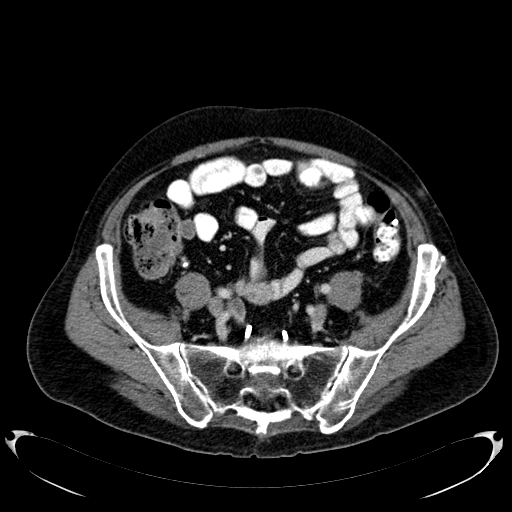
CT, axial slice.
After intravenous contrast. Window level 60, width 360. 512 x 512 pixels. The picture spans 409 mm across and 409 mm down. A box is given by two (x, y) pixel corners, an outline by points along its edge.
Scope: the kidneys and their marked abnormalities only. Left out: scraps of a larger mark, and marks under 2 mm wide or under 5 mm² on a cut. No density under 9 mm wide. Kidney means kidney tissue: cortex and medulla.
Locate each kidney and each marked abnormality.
No kidney is on this slice, which lies about 9 cm below the level of the kidneys.